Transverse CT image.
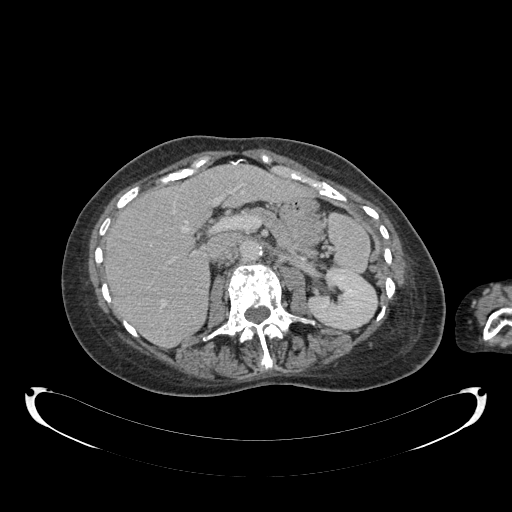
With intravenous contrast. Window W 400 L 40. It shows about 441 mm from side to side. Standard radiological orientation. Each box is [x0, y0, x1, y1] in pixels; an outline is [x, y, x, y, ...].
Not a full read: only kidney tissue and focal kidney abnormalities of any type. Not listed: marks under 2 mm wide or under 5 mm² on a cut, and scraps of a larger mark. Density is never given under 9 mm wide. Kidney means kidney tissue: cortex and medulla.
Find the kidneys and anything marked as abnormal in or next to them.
The right kidney is not seen on this cut. Left kidney [306, 266, 380, 332], cut through its interpolar region.
No focal abnormality is recorded in the left kidney on this cut.